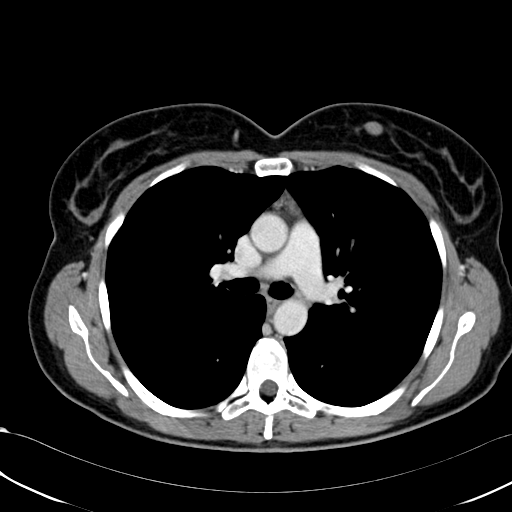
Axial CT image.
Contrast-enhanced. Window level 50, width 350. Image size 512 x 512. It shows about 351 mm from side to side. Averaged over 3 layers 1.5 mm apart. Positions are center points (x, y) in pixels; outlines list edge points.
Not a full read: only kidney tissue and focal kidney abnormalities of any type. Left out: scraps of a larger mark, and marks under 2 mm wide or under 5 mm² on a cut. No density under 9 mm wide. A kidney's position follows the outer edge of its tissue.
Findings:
No kidney is on this slice, which lies about 14 cm above the level of the kidneys.